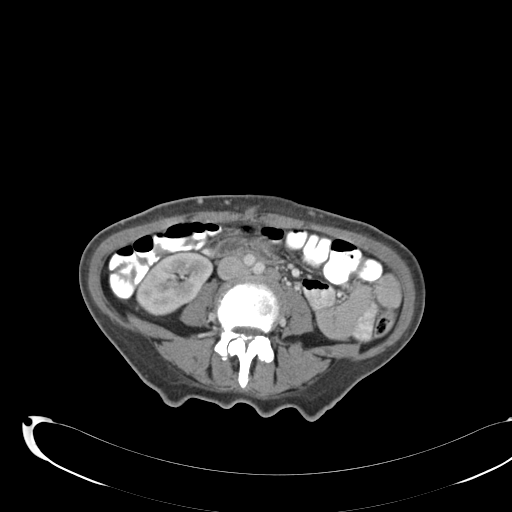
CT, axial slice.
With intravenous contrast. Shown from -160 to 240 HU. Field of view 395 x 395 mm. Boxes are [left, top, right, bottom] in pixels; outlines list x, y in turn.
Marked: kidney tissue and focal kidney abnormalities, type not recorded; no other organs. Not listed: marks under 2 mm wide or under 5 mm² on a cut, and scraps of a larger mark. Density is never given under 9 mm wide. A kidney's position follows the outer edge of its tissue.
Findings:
Right kidney [135, 251, 214, 316], at the level of its lower pole. No left kidney on this image.
No abnormality is recorded in the right kidney on this cut.